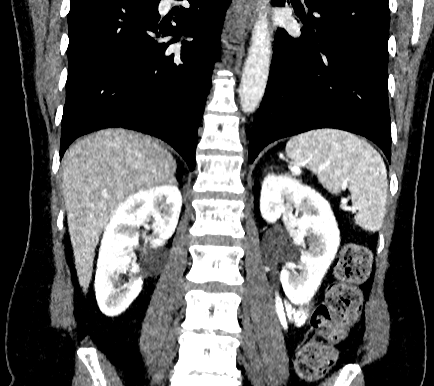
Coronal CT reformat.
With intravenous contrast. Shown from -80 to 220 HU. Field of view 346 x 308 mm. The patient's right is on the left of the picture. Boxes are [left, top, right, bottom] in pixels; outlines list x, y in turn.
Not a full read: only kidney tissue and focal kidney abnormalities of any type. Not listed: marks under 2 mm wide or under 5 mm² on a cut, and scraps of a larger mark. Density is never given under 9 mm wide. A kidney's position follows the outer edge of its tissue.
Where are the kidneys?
Right kidney tissue: outline [161, 185, 173, 185, 181, 193, 182, 206, 178, 226, 174, 233, 166, 240, 156, 239, 157, 235, 154, 234, 153, 230, 150, 230, 148, 233, 140, 234, 140, 237, 138, 238, 139, 243, 135, 250, 138, 263, 140, 266, 139, 273, 124, 274, 122, 278, 126, 281, 133, 278, 142, 278, 142, 289, 126, 310, 119, 315, 107, 316, 103, 314, 98, 305, 94, 285, 95, 271, 97, 269, 99, 262, 99, 250, 100, 244, 103, 239, 103, 232, 105, 230, 106, 225, 112, 218, 113, 213, 117, 207, 126, 199, 152, 187]. Left kidney tissue: outline [268, 177, 286, 177, 295, 182, 308, 185, 316, 190, 324, 197, 330, 205, 336, 219, 337, 226, 339, 228, 340, 243, 337, 255, 327, 268, 326, 272, 322, 277, 322, 281, 319, 283, 317, 291, 306, 303, 292, 302, 286, 295, 282, 282, 281, 271, 284, 269, 292, 269, 293, 267, 295, 267, 298, 264, 301, 255, 300, 250, 295, 241, 295, 228, 291, 226, 291, 221, 288, 216, 281, 216, 274, 224, 268, 224, 263, 220, 263, 217, 261, 215, 261, 194, 265, 180].
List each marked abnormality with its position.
No focal abnormality is marked in either kidney on this image.